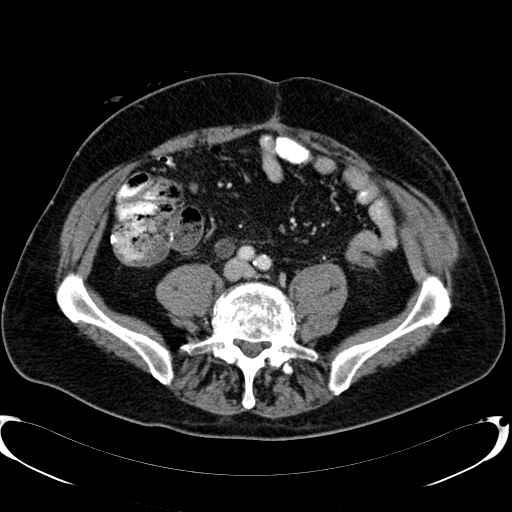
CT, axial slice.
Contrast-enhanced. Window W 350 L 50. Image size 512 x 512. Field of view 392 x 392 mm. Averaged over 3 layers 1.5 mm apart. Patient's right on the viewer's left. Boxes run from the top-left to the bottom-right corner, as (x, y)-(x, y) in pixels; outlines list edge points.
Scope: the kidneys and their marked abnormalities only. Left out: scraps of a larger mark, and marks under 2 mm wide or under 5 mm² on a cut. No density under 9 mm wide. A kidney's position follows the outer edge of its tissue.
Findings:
This slice is less than 3 cm below the level of the kidneys and shows no kidney.